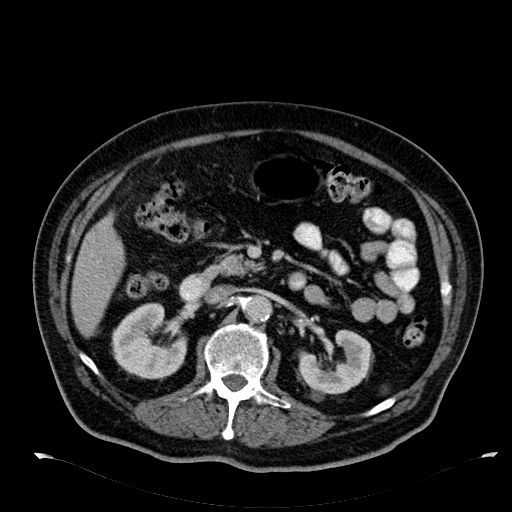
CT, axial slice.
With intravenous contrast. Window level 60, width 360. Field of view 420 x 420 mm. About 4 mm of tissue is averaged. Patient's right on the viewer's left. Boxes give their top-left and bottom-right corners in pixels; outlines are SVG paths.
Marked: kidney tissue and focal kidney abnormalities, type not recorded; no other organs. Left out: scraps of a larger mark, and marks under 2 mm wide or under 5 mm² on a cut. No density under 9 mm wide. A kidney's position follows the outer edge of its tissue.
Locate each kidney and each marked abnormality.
Right kidney tissue: x1=110 y1=301 x2=189 y2=381; the slice crosses its mid portion. Left kidney tissue: outline M345 329L362 336L371 344V367L369 368L366 378H364L354 388L348 390L346 393L325 395L319 389H311L310 386L302 378L299 369V352L304 350L309 354L315 356L318 365L324 371H327L329 369L330 371H334L339 363H343L346 361L344 348L335 343V334L339 330Z; the slice crosses its mid portion.
The left kidney has an abnormality of 14 x 11 mm, posteromedial part, at x1=308 y1=388 x2=326 y2=404; attenuation near 15 HU, near water density.